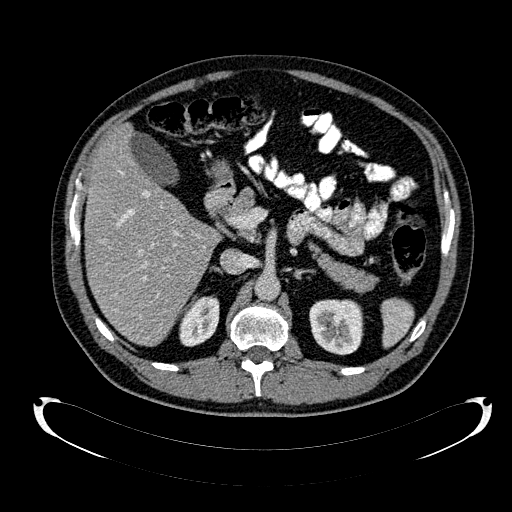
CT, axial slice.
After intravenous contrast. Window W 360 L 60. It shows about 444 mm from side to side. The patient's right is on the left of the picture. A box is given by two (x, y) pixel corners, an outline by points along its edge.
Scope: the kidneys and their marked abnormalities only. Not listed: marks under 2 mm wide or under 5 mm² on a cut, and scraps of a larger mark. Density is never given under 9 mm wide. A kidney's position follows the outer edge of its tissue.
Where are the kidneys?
The right renal parenchyma is at (177, 294)-(221, 349); the slice crosses its upper third. Left kidney tissue: (307, 298)-(364, 357), at the level of its upper third.
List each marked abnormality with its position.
No focal lesion is recorded in either kidney on this cut.